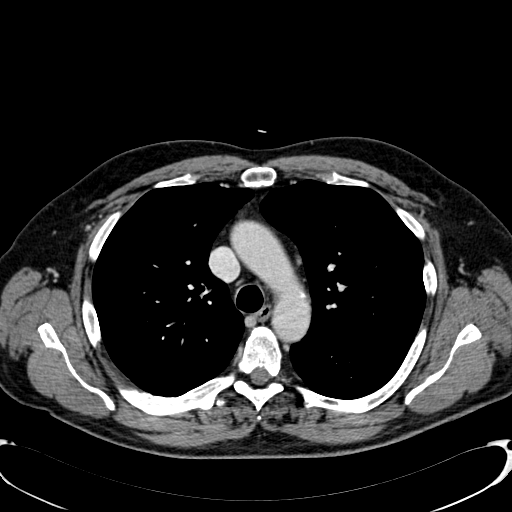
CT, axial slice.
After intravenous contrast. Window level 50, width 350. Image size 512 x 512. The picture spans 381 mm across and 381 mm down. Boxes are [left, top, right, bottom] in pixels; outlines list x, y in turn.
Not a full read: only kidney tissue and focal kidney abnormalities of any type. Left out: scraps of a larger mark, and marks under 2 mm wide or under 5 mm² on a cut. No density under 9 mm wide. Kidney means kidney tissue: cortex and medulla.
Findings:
This slice is about 21 cm above the level of the kidneys and shows no kidney.